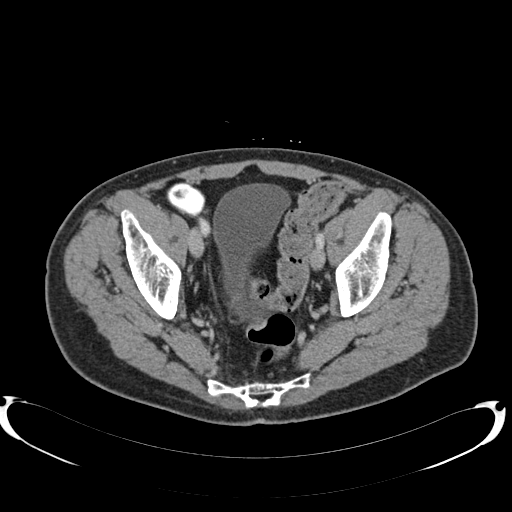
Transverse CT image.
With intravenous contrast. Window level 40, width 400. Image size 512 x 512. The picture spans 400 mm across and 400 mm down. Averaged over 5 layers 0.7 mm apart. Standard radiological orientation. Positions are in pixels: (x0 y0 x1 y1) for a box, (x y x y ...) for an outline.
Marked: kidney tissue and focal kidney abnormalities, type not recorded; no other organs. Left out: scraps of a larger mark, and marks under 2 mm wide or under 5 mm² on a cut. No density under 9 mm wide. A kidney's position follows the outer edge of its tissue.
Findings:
This slice is roughly 13 cm below the level of the kidneys and shows no kidney.